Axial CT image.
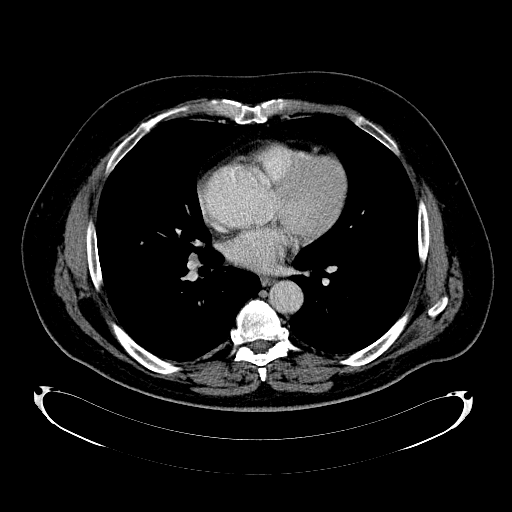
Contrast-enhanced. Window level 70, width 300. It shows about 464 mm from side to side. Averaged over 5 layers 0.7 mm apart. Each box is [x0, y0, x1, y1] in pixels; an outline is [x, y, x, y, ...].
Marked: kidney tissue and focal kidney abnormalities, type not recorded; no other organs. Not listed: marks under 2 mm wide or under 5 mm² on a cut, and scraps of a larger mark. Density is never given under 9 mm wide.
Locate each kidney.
The slice lies above the level of the kidneys, by about 13 cm; no kidney tissue is cut.
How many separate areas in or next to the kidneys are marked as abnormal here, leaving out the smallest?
None.